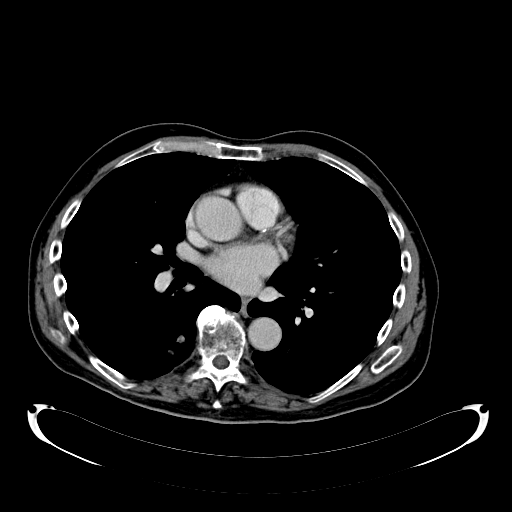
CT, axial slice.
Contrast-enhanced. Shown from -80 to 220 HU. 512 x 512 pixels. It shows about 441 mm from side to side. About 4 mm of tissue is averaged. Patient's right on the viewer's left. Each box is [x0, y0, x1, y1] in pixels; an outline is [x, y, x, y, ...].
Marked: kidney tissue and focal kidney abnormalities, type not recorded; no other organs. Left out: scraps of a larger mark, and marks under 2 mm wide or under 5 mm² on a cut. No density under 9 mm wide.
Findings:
The slice lies above the level of the kidneys, by roughly 11 cm; no kidney tissue is cut.